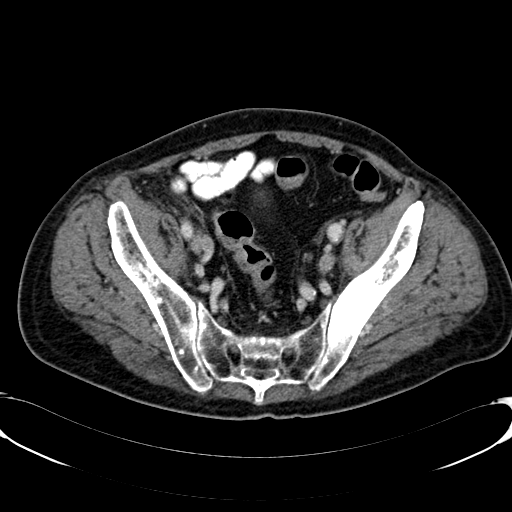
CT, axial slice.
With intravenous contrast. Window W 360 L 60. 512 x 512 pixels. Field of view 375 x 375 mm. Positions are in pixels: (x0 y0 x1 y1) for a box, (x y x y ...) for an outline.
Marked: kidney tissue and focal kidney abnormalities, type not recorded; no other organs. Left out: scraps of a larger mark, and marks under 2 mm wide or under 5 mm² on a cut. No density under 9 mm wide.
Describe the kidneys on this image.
No kidney is on this slice, which lies about 12 cm below the level of the kidneys.